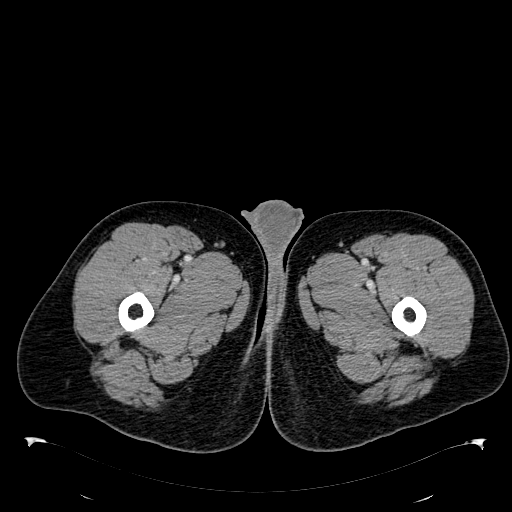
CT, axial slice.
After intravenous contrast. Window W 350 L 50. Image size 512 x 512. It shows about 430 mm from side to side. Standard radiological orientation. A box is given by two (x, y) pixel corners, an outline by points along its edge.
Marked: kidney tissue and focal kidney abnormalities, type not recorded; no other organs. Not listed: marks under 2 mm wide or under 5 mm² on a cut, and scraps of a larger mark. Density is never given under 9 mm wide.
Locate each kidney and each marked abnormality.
The slice lies below the level of the kidneys, by about 32 cm; no kidney tissue is cut.